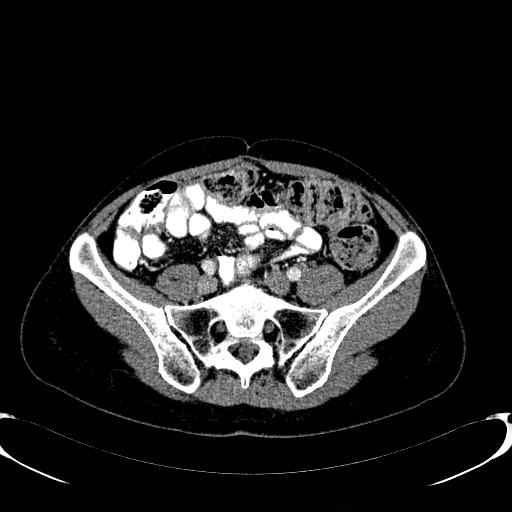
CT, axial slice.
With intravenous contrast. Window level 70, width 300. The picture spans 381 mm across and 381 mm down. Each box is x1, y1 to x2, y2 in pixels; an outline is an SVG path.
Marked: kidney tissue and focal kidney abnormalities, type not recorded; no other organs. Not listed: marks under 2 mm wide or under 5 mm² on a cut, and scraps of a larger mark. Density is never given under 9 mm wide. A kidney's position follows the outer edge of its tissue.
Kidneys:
This slice is roughly 8 cm below the level of the kidneys and shows no kidney.